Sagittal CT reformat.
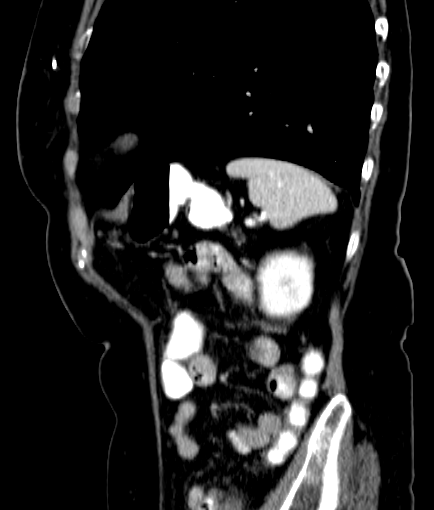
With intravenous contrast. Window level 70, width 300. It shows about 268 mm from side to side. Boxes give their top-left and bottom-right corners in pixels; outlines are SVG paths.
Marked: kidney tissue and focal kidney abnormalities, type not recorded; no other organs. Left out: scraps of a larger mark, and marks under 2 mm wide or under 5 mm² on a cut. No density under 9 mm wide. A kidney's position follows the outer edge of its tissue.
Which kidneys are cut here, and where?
Left kidney tissue: x1=256 y1=251 x2=315 y2=320.
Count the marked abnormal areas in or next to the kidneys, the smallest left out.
None.
No focal abnormality is marked in the left kidney on this image.